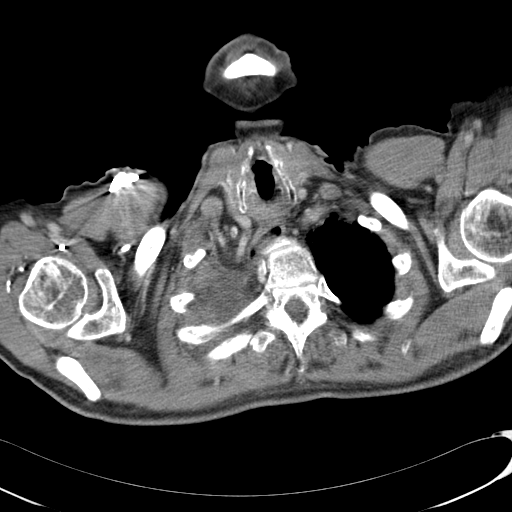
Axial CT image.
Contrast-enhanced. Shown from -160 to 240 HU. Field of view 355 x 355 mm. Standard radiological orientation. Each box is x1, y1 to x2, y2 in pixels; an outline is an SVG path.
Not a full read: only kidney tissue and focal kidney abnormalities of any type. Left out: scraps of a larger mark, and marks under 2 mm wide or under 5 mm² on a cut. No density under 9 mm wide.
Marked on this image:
No kidney is on this slice, which lies about 25 cm above the level of the kidneys.